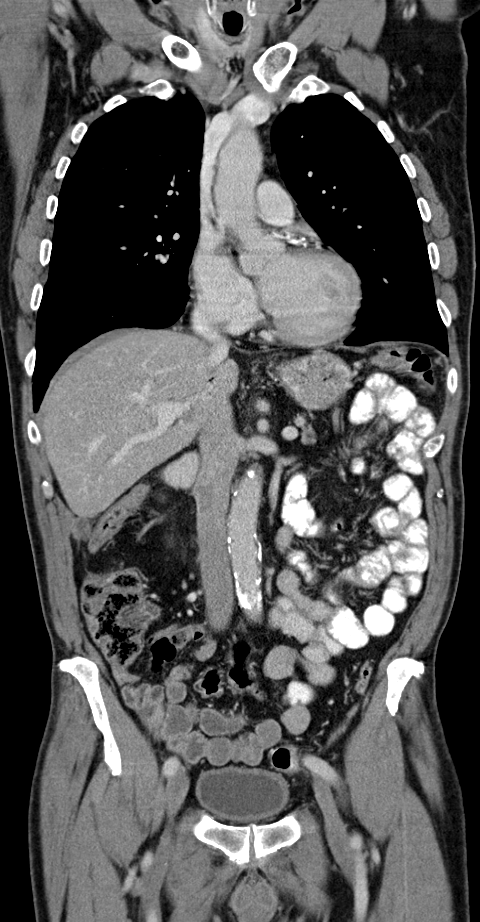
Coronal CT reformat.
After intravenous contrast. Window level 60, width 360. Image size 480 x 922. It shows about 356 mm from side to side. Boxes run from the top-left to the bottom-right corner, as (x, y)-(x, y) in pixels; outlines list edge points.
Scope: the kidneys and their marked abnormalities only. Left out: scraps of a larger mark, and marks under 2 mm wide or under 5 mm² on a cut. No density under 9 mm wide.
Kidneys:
No right kidney tissue is outlined on this cut, only the lesion. No left kidney on this image.
| Finding | Site and notes | Size | Density | Location |
|---|---|---|---|---|
| lesion, right kidney | seen only at its margin on this cut | - | - | (156, 492)-(168, 502) |